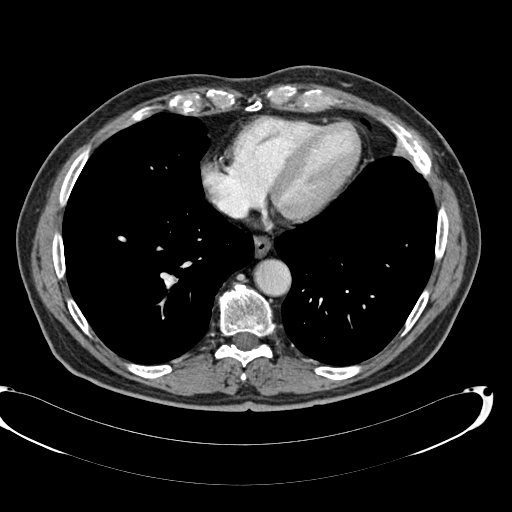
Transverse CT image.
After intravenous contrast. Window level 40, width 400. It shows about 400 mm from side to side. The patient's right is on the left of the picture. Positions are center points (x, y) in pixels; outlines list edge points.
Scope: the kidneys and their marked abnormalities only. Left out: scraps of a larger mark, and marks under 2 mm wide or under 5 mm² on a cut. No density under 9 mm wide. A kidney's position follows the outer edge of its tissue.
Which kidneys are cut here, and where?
The slice lies above the level of the kidney, by roughly 10 cm; no kidney tissue is cut.
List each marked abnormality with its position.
None.